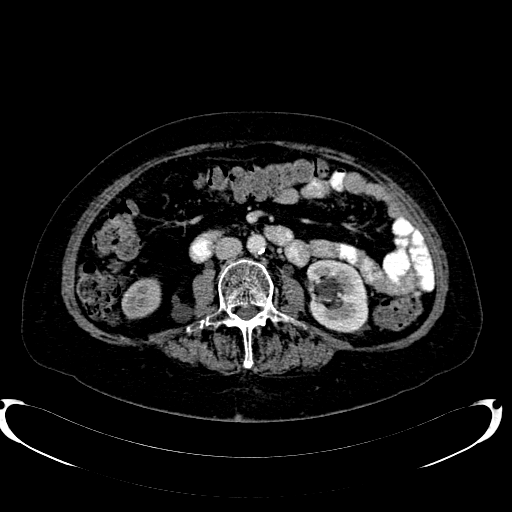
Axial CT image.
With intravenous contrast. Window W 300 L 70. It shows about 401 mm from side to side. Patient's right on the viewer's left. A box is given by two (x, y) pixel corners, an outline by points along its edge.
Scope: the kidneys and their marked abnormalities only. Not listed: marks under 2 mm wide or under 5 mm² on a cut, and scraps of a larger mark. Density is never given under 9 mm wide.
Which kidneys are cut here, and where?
Right kidney (121, 276)-(163, 320), at the level of its lower third. Left kidney (304, 257)-(370, 334).
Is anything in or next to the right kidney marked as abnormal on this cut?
No. No focal abnormality is recorded in the right kidney on this cut.
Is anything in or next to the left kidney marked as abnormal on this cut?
No. The left kidney shows no marked focal abnormality here.